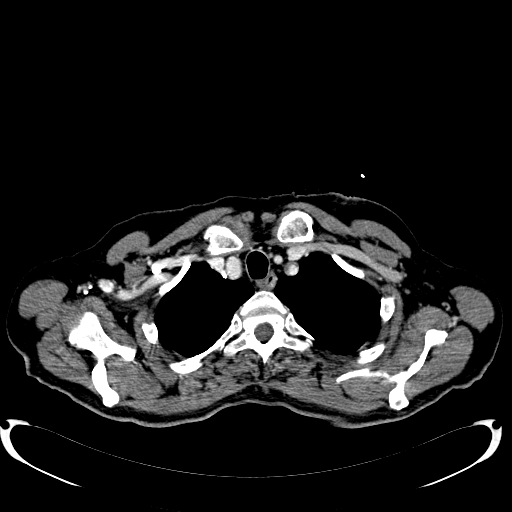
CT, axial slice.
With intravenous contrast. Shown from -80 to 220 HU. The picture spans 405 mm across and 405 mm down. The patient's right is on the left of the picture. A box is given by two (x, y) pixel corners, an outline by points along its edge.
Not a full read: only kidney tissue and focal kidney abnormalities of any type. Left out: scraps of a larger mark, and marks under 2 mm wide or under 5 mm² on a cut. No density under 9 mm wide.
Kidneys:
No kidney is on this slice, which lies about 26 cm above the level of the kidney.